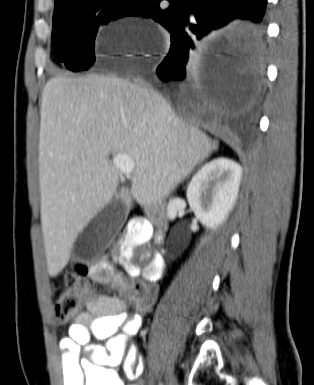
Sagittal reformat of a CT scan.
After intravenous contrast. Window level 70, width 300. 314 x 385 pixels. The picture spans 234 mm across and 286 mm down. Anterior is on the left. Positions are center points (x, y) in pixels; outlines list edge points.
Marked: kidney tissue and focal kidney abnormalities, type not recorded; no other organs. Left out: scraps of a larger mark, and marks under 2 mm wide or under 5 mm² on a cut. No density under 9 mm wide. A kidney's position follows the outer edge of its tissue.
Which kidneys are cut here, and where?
Right kidney tissue: outline (218, 157) (232, 159) (238, 163) (240, 166) (241, 179) (239, 182) (236, 200) (231, 207) (226, 219) (215, 228) (206, 228) (196, 218) (190, 206) (187, 198) (187, 188) (192, 182) (192, 179) (196, 176) (199, 171).
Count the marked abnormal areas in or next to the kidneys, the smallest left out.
None.
No focal abnormality is marked in the right kidney on this image.